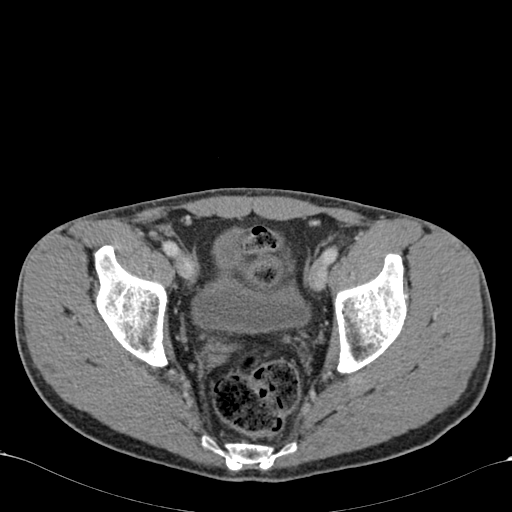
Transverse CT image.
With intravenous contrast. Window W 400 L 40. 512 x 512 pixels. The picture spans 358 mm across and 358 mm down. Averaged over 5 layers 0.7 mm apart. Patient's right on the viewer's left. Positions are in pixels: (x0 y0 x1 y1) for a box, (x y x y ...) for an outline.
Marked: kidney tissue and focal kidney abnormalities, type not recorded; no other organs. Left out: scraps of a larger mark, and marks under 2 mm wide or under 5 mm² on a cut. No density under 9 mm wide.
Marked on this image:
The slice lies below the level of the kidney, by about 14 cm; no kidney tissue is cut.